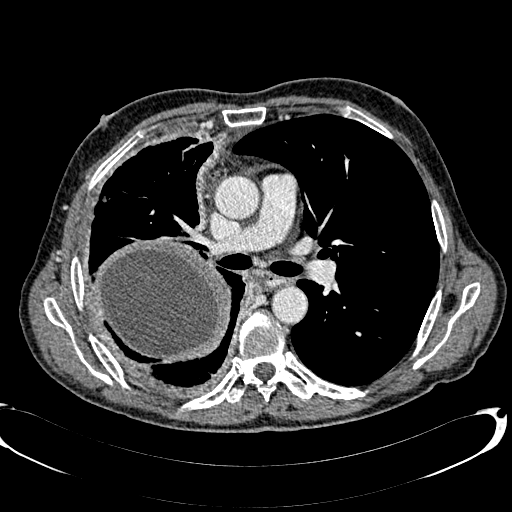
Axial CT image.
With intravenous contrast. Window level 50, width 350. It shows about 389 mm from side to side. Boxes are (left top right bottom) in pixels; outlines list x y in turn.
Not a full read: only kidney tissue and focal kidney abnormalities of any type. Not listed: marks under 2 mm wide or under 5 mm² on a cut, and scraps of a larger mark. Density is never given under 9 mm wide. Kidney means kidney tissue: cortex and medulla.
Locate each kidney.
This slice is roughly 15 cm above the level of the kidney and shows no kidney.
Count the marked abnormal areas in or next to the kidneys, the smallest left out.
None.